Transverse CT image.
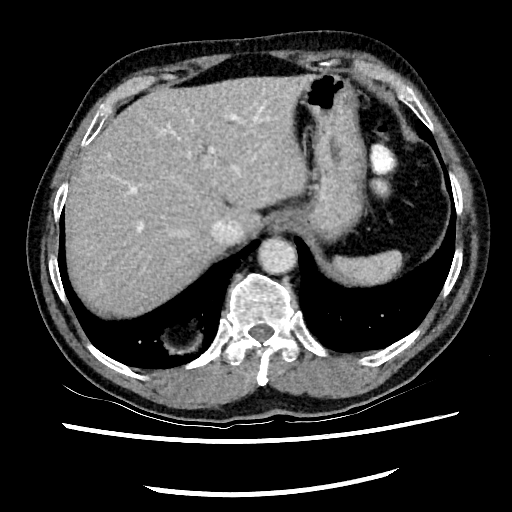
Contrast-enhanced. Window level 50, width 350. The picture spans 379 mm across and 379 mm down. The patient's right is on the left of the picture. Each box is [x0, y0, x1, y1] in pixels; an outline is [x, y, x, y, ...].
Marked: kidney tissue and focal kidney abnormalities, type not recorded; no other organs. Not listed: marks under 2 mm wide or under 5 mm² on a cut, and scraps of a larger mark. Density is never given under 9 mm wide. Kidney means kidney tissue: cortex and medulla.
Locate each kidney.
The slice lies above the level of the kidneys, by roughly 4 cm; no kidney tissue is cut.
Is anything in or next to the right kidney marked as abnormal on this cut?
No.
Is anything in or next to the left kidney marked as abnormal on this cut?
No.